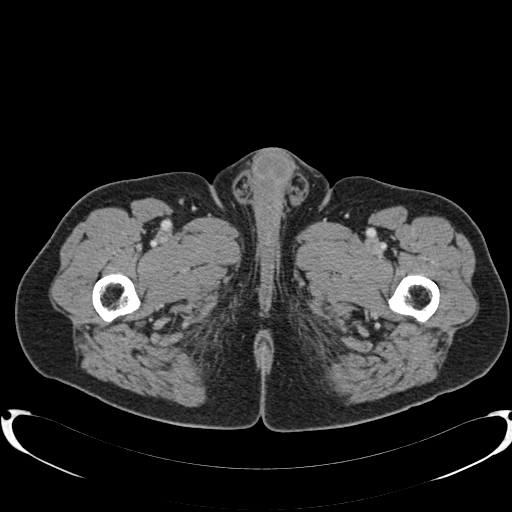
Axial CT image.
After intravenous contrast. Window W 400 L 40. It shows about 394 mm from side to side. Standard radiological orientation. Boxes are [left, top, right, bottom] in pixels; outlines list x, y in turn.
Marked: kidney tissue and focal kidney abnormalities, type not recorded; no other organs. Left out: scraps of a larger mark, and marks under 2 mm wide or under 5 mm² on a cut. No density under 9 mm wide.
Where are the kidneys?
This slice is roughly 25 cm below the level of the kidneys and shows no kidney.
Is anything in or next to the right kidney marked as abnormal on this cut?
No.
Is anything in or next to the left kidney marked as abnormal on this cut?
No.